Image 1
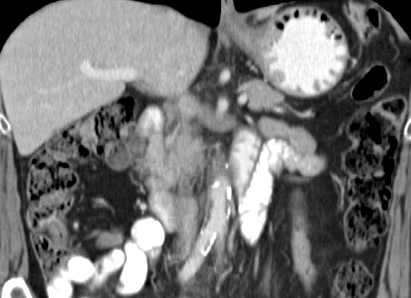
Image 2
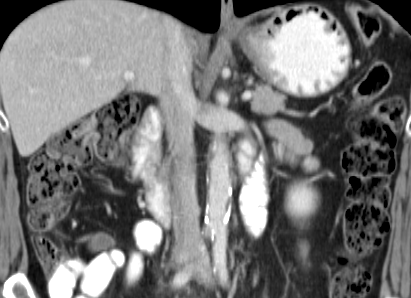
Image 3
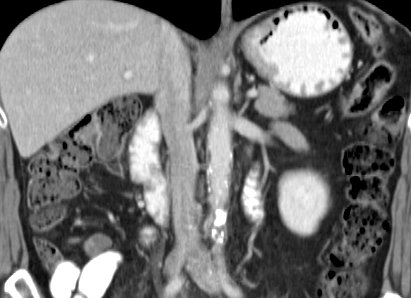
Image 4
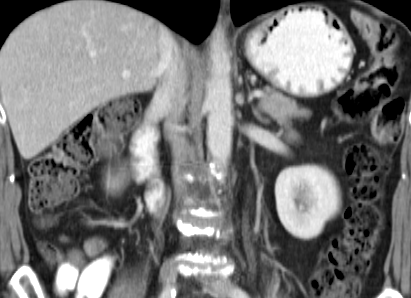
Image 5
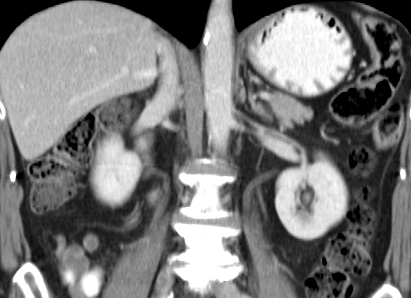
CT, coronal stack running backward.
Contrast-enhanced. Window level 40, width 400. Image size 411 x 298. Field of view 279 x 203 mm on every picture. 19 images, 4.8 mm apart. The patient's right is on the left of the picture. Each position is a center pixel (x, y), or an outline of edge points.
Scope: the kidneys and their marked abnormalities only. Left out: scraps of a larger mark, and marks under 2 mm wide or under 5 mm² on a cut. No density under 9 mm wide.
The left kidney comes into view on image 2. Right kidney: first seen on image 5. Image 3: left kidney center (303, 204). No focal lesion is marked on images 1 to 5.
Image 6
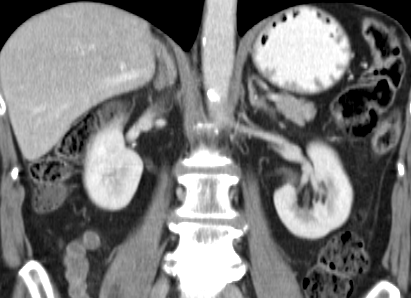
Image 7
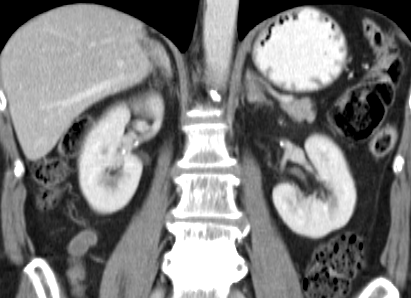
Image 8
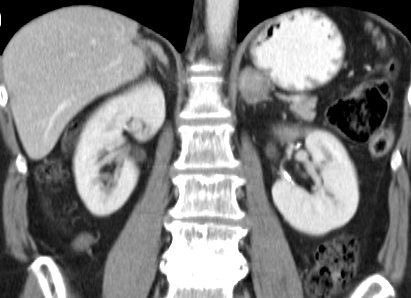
On image 6, right kidney center (113, 167) and left kidney center (312, 191). Images 6 to 8: no focal lesion recorded.
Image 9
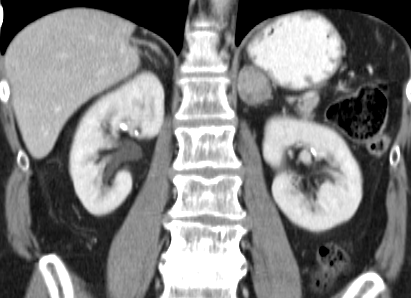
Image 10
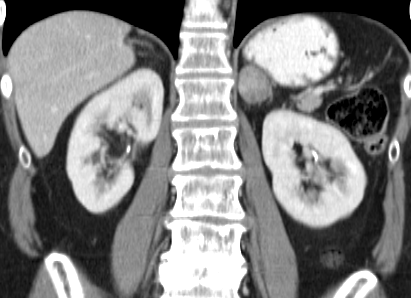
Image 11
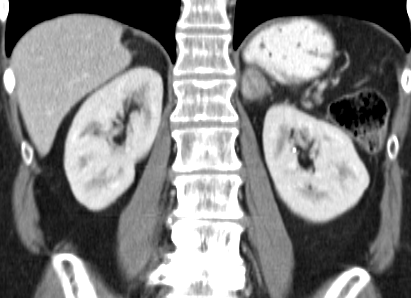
On image 11, right kidney center (113, 139) and left kidney center (316, 163). No focal lesion is marked on images 9 to 11.
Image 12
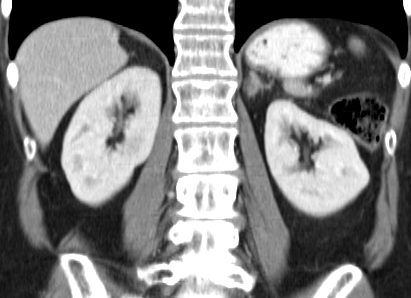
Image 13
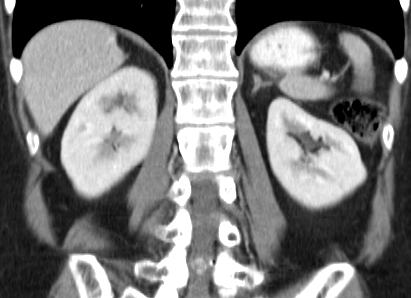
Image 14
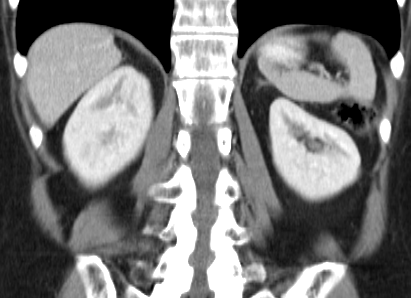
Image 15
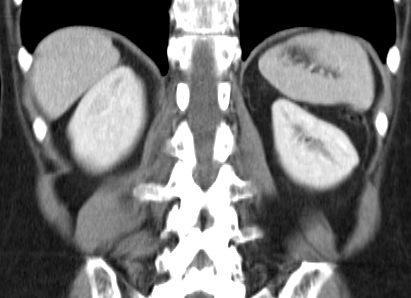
Image 13: right kidney center (109, 131) and left kidney center (316, 153). Images 12 to 15: no focal lesion recorded.
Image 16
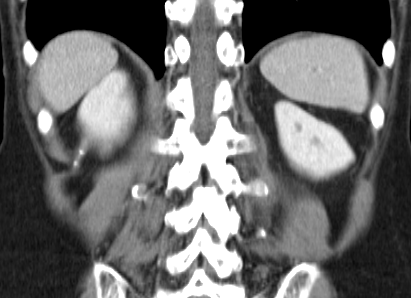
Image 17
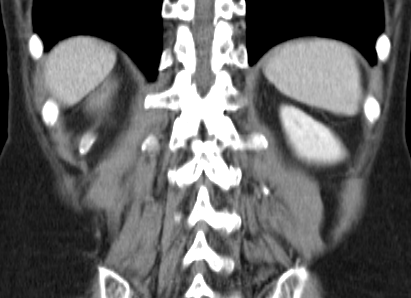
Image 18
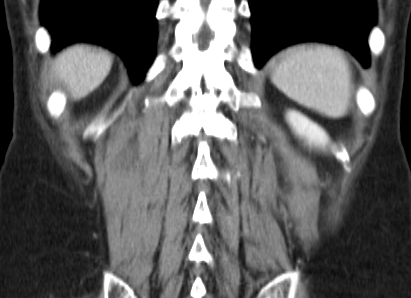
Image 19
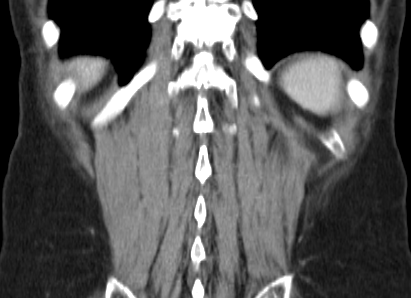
Image 17: right kidney center (100, 99) and left kidney center (312, 133). No focal lesion is marked on images 16 to 19. Right kidney: last seen on image 17. Left kidney: last seen on image 18.
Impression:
Right kidney: about 11 cm long, about 160 mL of kidney tissue, no marked focal lesions.
Left kidney: about 11 cm long, about 170 mL of kidney tissue, no marked focal lesions.